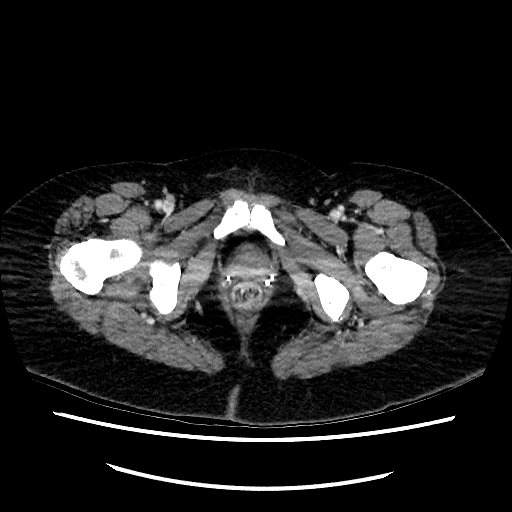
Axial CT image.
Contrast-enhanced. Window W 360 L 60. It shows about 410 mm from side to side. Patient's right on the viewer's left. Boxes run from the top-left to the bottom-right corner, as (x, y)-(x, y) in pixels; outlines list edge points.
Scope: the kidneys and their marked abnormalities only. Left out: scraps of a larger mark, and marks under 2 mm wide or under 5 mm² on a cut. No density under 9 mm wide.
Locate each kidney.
The slice lies below the level of the kidneys, by roughly 16 cm; no kidney tissue is cut.
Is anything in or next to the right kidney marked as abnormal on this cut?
No.
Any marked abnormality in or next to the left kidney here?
No.